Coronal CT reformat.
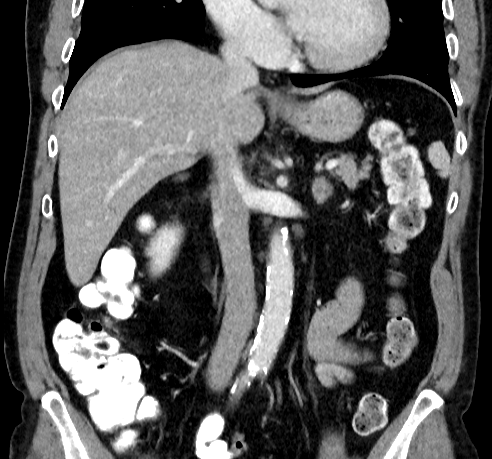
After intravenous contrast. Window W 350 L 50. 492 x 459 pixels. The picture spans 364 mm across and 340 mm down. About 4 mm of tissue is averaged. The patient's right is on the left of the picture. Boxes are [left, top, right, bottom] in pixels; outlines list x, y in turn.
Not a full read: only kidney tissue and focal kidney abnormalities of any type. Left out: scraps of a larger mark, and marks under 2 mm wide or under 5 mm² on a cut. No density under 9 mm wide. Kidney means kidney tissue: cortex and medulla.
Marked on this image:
The right renal parenchyma is at [146, 223, 182, 276]. The left kidney is not seen on this cut.
The right kidney shows no marked lesion here.